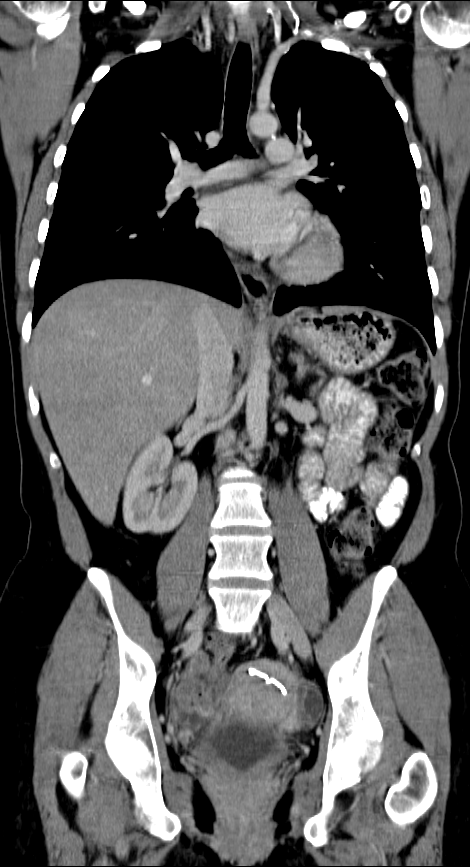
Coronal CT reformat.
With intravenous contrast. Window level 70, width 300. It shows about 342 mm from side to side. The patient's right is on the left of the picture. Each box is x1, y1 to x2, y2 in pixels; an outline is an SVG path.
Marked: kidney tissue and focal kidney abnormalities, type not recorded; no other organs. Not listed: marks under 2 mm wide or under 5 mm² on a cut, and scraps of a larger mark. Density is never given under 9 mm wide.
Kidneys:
Right kidney tissue: outline M158 435L166 436L171 442V459L168 464L161 468L163 469V486L166 489H170L173 486V473L177 465L185 462H191L195 465L198 474L197 490L185 513L182 522L173 531L167 534L158 535L153 533H131L123 524L121 512L122 498L125 491L123 484L132 466V463L135 461L148 442Z. No left kidney on this image.
No focal abnormality is marked in the right kidney on this image.